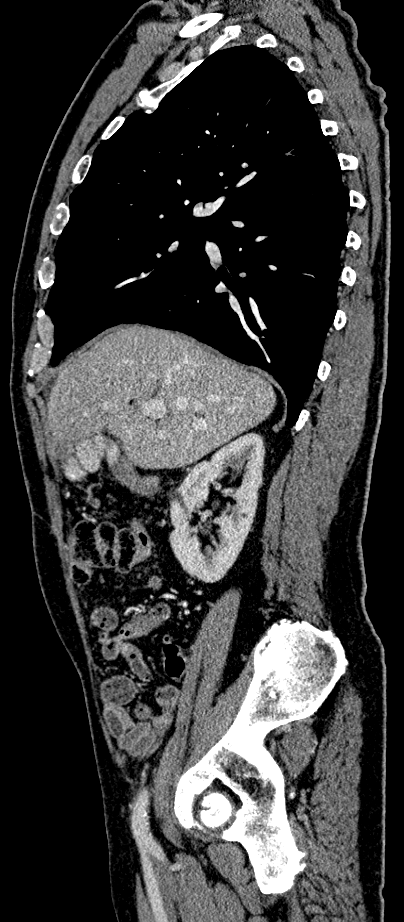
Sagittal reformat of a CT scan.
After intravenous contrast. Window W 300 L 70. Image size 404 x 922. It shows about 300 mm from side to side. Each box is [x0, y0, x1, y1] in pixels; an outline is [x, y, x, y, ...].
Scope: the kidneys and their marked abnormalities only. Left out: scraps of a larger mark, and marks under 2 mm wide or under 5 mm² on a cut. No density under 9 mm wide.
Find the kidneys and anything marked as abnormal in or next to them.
Right kidney tissue: outline [246, 433, 255, 433, 262, 439, 265, 451, 262, 471, 262, 481, 257, 491, 258, 506, 247, 532, 245, 542, 237, 559, 231, 568, 221, 580, 215, 583, 204, 583, 198, 577, 188, 573, 183, 569, 180, 561, 171, 547, 171, 531, 173, 529, 173, 527, 171, 524, 172, 513, 170, 511, 170, 503, 179, 502, 181, 506, 186, 510, 187, 509, 181, 493, 177, 490, 183, 483, 191, 468, 207, 461, 214, 453].
Abnormality of the right kidney, anterior interpolar region, 20 mm, at [165, 489, 188, 512]; about 20 HU inside, hypodense to the adjacent parenchyma (130 HU).
Right renal abnormality, at [242, 513, 248, 518]; smaller than 5 mm in this plane.